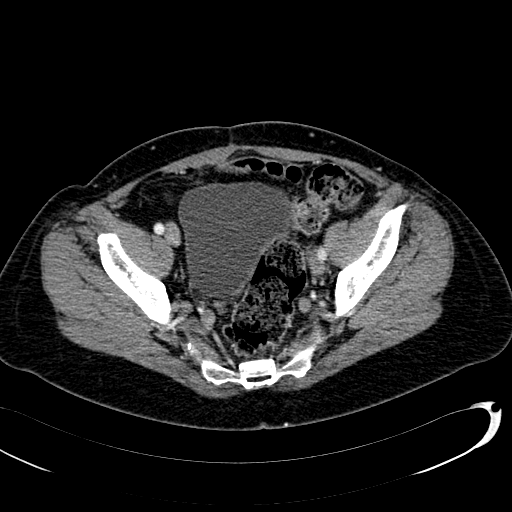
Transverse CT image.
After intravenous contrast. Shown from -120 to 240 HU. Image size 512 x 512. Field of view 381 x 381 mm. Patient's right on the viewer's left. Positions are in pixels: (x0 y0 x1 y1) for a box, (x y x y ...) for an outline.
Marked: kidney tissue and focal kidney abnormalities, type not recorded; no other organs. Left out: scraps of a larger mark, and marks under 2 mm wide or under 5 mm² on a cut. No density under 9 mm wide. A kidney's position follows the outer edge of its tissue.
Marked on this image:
No kidney is on this slice, which lies about 10 cm below the level of the kidneys.